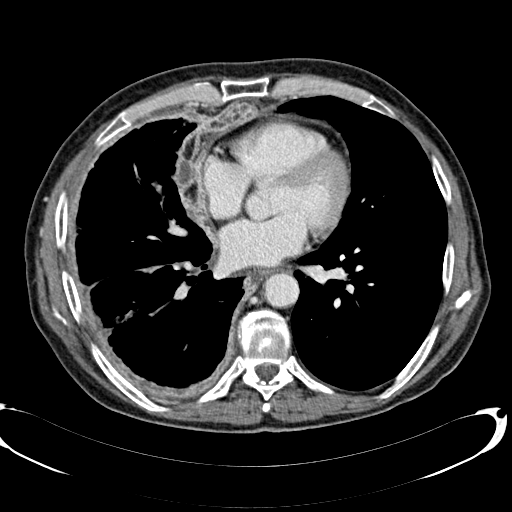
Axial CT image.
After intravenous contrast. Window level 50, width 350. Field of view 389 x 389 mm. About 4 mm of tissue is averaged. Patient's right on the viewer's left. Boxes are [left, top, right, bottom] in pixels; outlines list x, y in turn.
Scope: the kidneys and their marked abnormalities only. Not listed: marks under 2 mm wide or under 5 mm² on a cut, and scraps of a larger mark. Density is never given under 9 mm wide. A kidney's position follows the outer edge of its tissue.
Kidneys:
This slice is about 11 cm above the level of the kidney and shows no kidney.